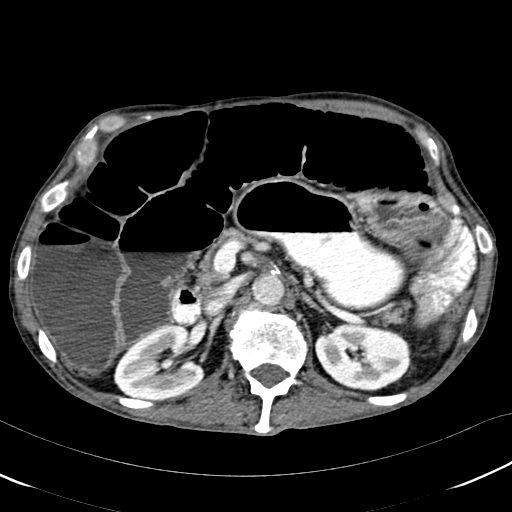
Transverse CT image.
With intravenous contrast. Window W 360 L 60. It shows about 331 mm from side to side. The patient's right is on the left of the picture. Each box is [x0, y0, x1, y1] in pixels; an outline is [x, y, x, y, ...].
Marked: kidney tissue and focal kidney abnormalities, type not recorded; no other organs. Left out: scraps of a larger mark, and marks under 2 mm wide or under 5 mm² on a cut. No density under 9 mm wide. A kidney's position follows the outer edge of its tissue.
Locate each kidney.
Right kidney tissue: outline [165, 327, 186, 328, 184, 330, 188, 332, 189, 337, 187, 342, 181, 347, 177, 349, 166, 348, 155, 358, 155, 364, 158, 369, 157, 373, 161, 376, 165, 376, 178, 371, 187, 364, 194, 364, 203, 369, 203, 377, 201, 381, 190, 390, 178, 393, 176, 395, 177, 396, 171, 396, 163, 399, 142, 399, 128, 395, 116, 383, 115, 372, 118, 365, 125, 355, 143, 339], cut through its mid portion. Left kidney tissue: outline [352, 325, 373, 327, 376, 329, 384, 330, 400, 338, 405, 343, 408, 349, 407, 369, 406, 368, 404, 372, 391, 384, 388, 384, 377, 390, 363, 390, 352, 388, 339, 383, 329, 373, 326, 372, 320, 361, 318, 361, 316, 342, 317, 343, 320, 338, 329, 337, 334, 330]; the slice crosses its mid portion.
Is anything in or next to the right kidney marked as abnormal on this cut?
No. No focal abnormality is recorded in the right kidney on this cut.
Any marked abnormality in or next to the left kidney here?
No. No focal abnormality is recorded in the left kidney on this cut.